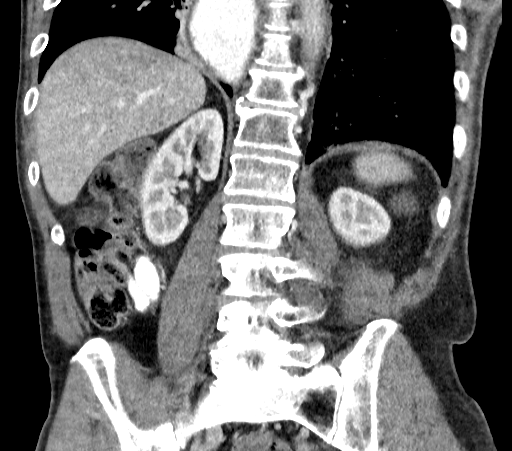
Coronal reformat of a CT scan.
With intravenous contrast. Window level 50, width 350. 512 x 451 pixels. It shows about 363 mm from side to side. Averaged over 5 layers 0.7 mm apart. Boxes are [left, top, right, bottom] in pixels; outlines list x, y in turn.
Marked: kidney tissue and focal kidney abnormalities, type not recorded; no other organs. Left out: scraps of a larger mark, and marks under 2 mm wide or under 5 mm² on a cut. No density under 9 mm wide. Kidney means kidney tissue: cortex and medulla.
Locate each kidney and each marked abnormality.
The right renal parenchyma is at [140, 107, 226, 248]. The left renal parenchyma is at [327, 185, 391, 247].
No lesion is recorded in the left kidney on this cut.